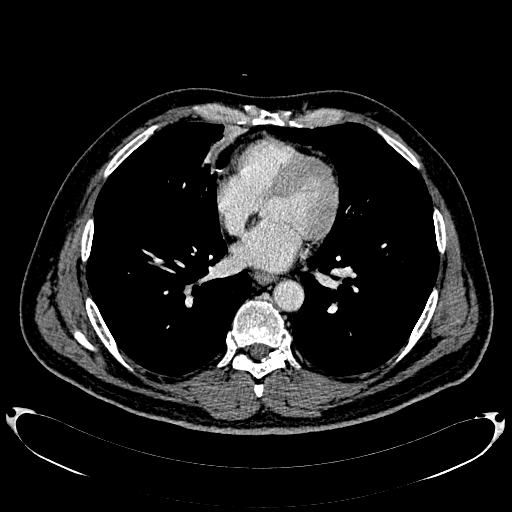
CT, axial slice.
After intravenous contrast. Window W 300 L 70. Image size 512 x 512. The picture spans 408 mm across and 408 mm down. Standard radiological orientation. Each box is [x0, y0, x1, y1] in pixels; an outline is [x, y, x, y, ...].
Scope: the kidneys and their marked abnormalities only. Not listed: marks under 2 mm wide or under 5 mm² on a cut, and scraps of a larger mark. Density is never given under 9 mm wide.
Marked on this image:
No kidney is on this slice, which lies about 14 cm above the level of the kidneys.